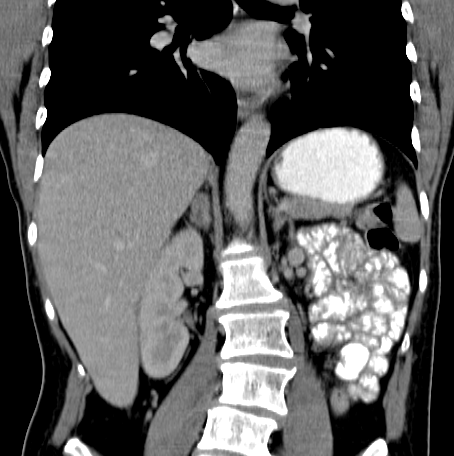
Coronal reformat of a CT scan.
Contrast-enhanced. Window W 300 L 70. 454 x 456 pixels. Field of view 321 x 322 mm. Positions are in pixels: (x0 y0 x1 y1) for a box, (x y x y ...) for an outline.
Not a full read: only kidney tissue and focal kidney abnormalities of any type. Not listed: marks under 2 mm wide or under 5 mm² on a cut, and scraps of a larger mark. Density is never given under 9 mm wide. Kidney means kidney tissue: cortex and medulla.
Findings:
The right renal parenchyma is at (138 227 205 381). No left kidney on this image.
The right kidney shows no marked focal lesion here.